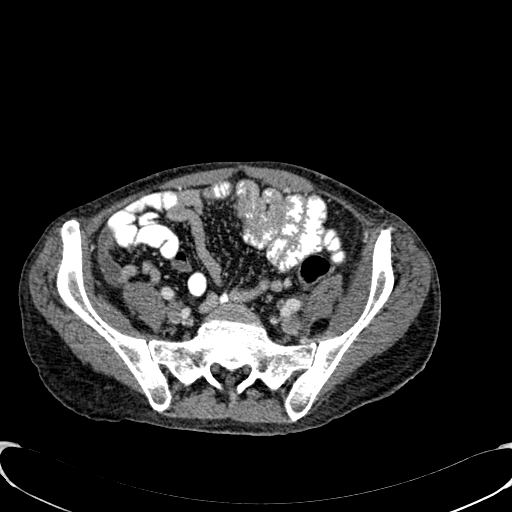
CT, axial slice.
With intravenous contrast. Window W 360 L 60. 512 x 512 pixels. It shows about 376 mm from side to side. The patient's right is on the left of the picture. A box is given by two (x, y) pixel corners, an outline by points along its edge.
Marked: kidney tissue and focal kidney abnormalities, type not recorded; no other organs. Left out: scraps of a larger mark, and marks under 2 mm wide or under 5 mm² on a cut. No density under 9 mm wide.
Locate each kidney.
The slice lies below the level of the kidneys, by about 8 cm; no kidney tissue is cut.
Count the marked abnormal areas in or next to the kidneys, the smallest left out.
None.